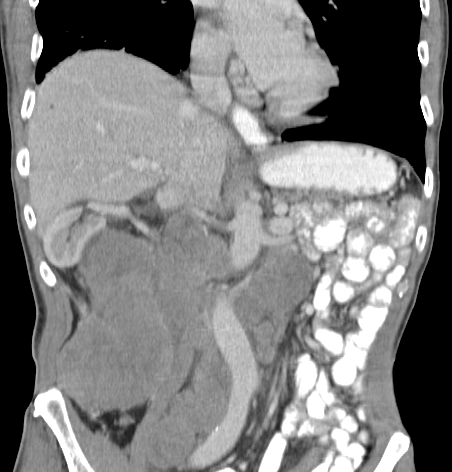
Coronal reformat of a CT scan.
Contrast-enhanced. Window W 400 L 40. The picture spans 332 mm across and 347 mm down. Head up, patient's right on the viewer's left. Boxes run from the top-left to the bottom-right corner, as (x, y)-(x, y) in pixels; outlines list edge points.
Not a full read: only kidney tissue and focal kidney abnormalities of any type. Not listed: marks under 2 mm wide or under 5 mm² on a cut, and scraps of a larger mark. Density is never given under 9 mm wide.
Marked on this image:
Right kidney tissue: outline (76, 207) (81, 210) (78, 219) (80, 222) (82, 222) (94, 210) (105, 210) (107, 213) (107, 225) (106, 228) (98, 236) (94, 237) (88, 243) (77, 265) (70, 268) (59, 268) (57, 266) (52, 265) (47, 258) (44, 250) (45, 242) (43, 236) (46, 232) (48, 225) (55, 217) (60, 213). The left kidney is not seen on this cut.
The right kidney shows no marked abnormality here.